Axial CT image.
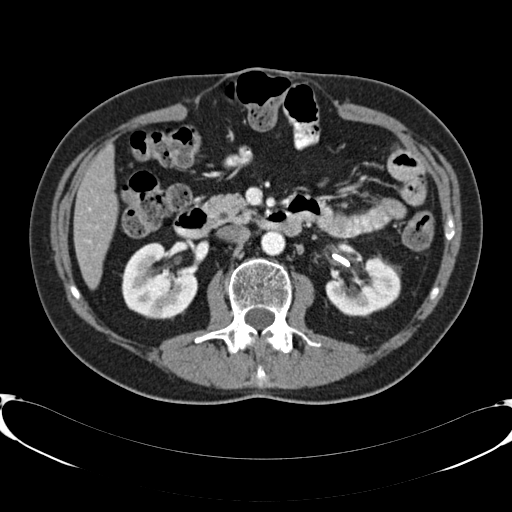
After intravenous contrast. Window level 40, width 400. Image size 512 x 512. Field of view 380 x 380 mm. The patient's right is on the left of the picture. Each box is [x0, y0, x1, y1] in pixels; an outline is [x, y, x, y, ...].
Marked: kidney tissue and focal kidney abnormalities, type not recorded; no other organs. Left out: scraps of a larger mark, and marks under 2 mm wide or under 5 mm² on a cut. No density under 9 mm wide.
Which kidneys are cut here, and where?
Right kidney tissue: outline [150, 244, 159, 244, 163, 248, 162, 259, 155, 261, 151, 266, 153, 276, 167, 274, 167, 277, 171, 280, 172, 284, 173, 284, 175, 280, 183, 274, 194, 275, 195, 279, 197, 280, 197, 291, 195, 292, 194, 298, 191, 300, 189, 306, 182, 313, 176, 314, 174, 317, 148, 317, 147, 315, 139, 314, 127, 305, 127, 303, 125, 302, 124, 295, 122, 293, 124, 272, 125, 268, 127, 267, 128, 261, 137, 251, 145, 247, 146, 245], cut through its mid portion. Left kidney tissue: outline [369, 259, 380, 259, 384, 263, 392, 267, 400, 279, 399, 295, 391, 305, 385, 307, 384, 309, 374, 311, 373, 313, 368, 315, 349, 315, 342, 313, 327, 296, 327, 283, 331, 280, 337, 280, 338, 282, 342, 283, 347, 294, 356, 296, 360, 293, 362, 287, 372, 285, 373, 280, 366, 272, 364, 267, 366, 261], at the level of its mid portion.
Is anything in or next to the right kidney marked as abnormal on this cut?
No. No focal abnormality is marked in the right kidney on this image.
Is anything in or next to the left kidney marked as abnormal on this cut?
No. No abnormality is recorded in the left kidney on this cut.